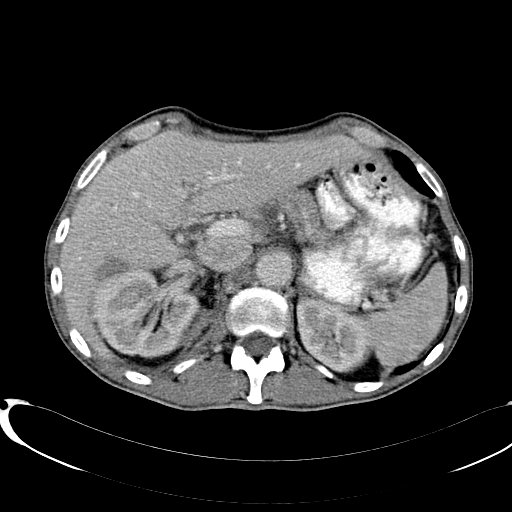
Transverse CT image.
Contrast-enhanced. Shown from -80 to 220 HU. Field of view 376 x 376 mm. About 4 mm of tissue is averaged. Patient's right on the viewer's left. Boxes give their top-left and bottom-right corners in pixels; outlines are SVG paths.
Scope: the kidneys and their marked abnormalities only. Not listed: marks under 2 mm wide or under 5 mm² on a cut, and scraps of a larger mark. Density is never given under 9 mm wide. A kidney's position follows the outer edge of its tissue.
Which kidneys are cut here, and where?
Right kidney tissue: x1=92 y1=262 x2=201 y2=359. Left kidney tissue: x1=295 y1=297 x2=371 y2=374, at the level of its upper third.
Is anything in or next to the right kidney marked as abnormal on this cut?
No. No focal abnormality is marked in the right kidney on this image.
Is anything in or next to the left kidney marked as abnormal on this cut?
No. No abnormality is recorded in the left kidney on this cut.